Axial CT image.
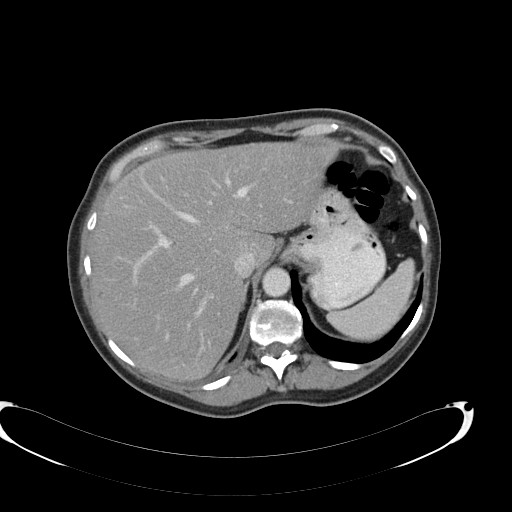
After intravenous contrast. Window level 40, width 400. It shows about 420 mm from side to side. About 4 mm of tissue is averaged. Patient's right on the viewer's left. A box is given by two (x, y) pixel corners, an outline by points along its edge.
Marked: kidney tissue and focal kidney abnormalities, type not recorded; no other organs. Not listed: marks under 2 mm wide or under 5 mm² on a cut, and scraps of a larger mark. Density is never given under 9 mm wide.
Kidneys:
No kidney is on this slice, which lies less than 3 cm above the level of the kidneys.